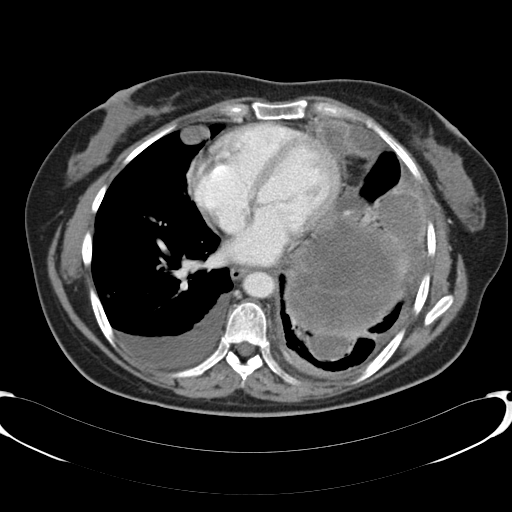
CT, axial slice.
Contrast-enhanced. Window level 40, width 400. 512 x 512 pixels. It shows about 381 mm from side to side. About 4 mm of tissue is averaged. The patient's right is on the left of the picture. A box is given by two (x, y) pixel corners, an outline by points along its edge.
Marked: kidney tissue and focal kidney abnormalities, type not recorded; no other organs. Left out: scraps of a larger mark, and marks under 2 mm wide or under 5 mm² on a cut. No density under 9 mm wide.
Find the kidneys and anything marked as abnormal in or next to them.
This slice is about 8 cm above the level of the kidneys and shows no kidney.